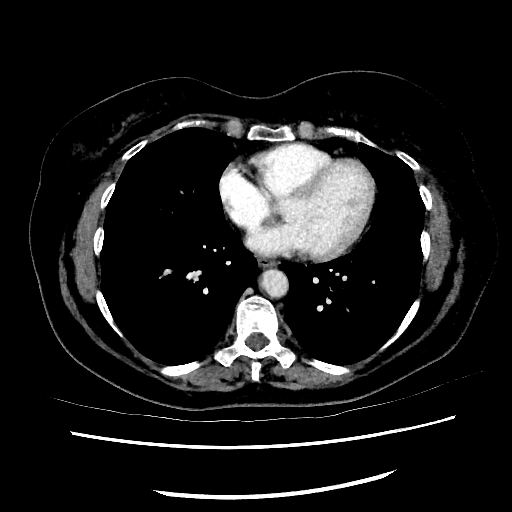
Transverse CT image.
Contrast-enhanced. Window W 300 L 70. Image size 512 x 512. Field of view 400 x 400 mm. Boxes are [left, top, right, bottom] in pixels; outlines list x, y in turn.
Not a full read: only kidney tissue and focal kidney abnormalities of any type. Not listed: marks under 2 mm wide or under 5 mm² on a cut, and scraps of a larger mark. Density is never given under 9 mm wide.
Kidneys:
This slice is roughly 8 cm above the level of the kidneys and shows no kidney.